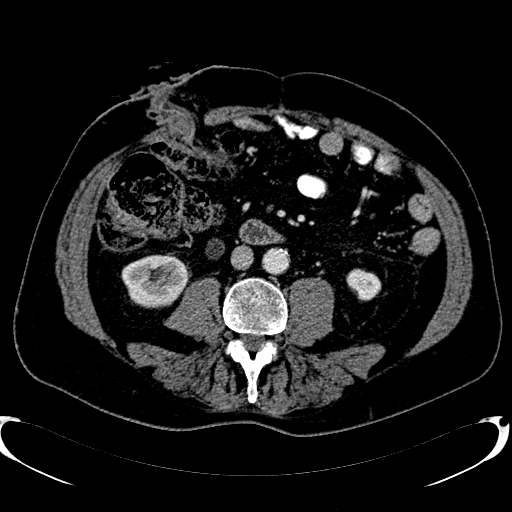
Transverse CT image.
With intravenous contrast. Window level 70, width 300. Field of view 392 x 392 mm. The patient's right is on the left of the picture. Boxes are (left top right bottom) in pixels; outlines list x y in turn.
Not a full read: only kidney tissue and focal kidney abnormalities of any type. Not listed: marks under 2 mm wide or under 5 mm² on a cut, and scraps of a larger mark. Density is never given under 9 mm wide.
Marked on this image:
Right kidney tissue: (121 254 190 309); the slice crosses its lower pole. Left kidney tissue: (345 267 383 302), cut through its lower pole.
No focal lesion is recorded in either kidney on this cut.